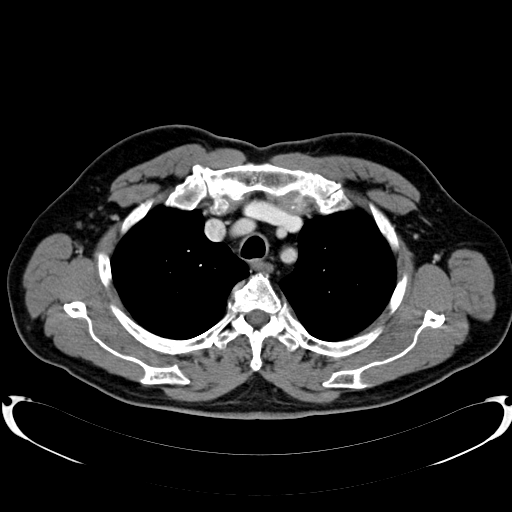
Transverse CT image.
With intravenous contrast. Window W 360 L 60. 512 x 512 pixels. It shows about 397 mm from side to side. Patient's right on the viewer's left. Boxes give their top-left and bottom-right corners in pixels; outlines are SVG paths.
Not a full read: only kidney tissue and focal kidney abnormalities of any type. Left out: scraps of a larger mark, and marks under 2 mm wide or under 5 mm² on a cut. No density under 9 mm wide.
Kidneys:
The slice lies above the level of the kidneys, by roughly 23 cm; no kidney tissue is cut.